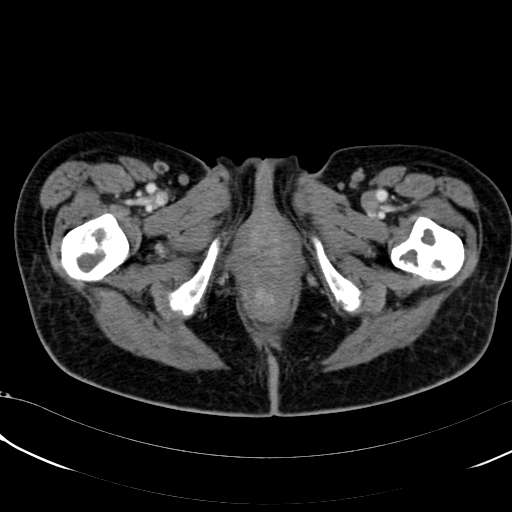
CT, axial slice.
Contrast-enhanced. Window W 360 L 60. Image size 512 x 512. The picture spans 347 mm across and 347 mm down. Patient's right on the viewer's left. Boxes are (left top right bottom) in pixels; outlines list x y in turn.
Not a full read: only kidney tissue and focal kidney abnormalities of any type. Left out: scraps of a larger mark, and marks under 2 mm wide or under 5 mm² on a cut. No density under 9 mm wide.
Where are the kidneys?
The slice lies below the level of the kidneys, by roughly 20 cm; no kidney tissue is cut.
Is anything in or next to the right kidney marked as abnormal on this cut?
No.
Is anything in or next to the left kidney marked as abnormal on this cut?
No.